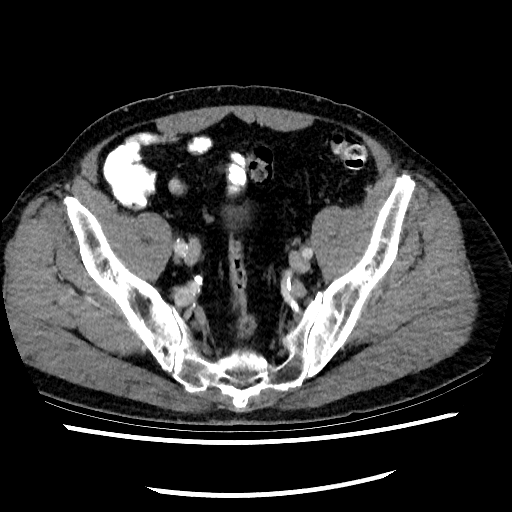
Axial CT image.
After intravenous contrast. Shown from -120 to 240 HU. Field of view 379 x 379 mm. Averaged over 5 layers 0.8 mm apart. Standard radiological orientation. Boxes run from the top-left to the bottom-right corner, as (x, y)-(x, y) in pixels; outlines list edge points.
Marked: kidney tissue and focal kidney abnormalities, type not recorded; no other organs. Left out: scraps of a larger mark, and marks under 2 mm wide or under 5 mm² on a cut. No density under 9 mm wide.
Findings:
This slice is about 12 cm below the level of the kidneys and shows no kidney.